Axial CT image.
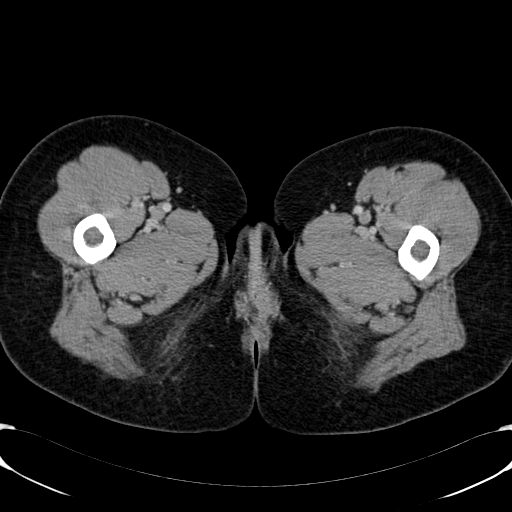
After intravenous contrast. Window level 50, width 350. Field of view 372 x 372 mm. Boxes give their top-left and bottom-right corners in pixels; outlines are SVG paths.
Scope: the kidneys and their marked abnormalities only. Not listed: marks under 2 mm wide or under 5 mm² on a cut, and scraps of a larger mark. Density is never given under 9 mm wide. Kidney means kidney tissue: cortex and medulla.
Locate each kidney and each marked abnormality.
This slice is about 23 cm below the level of the kidneys and shows no kidney.